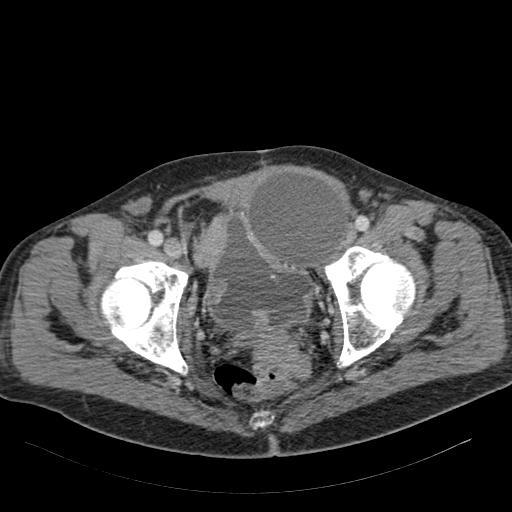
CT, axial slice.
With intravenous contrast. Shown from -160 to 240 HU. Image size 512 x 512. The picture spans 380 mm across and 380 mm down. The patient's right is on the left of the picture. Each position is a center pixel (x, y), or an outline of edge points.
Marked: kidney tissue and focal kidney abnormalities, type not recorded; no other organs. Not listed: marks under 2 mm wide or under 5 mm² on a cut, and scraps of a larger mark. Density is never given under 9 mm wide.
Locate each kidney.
This slice is roughly 15 cm below the level of the kidneys and shows no kidney.
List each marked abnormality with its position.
None.